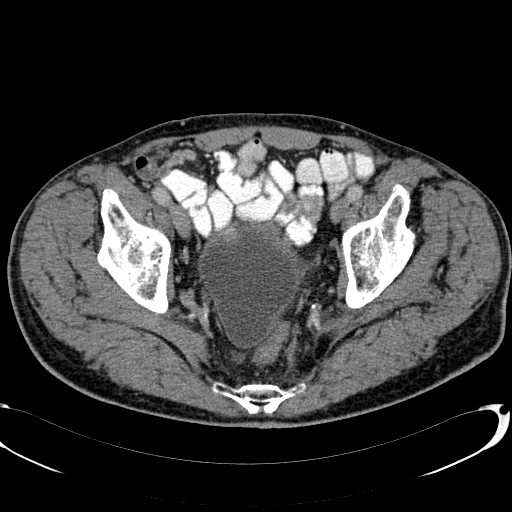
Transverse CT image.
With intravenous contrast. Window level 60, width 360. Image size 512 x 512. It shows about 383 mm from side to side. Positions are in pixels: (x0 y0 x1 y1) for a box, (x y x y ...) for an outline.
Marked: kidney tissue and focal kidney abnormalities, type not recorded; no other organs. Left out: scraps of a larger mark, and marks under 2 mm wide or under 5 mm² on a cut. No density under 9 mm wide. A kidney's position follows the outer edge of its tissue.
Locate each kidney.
The slice lies below the level of the kidneys, by about 7 cm; no kidney tissue is cut.
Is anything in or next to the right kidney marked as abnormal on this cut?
No.
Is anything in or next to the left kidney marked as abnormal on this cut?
No.